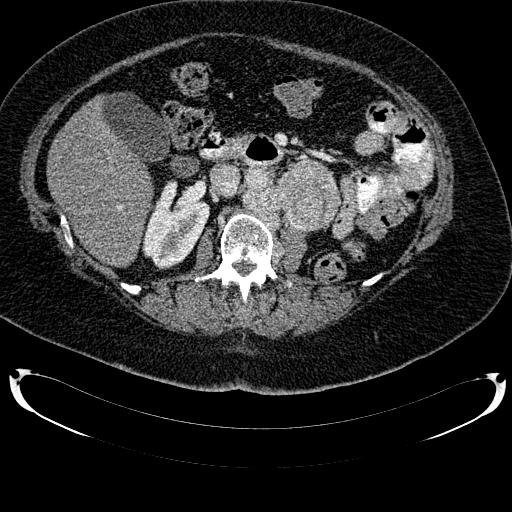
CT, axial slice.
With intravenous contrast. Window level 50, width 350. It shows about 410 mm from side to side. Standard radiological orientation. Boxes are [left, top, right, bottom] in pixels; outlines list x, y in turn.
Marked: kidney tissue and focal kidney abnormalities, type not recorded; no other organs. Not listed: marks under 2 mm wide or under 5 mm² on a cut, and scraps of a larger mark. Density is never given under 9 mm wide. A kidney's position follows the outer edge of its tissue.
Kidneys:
The right renal parenchyma is at [142, 177, 211, 270]. The left renal fossa holds no kidney.
No focal abnormality is marked in the right kidney on this image.